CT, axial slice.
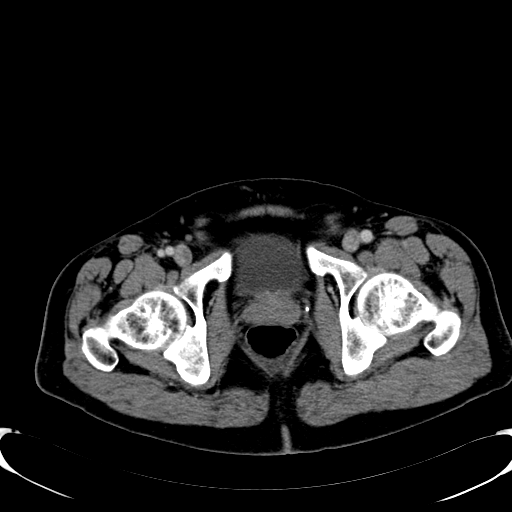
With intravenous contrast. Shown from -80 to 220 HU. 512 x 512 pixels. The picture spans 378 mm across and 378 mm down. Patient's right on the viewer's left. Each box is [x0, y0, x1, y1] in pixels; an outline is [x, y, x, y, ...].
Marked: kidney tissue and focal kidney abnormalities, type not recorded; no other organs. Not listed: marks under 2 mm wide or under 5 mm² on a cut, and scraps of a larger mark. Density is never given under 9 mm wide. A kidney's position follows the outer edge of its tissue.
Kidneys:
The slice lies below the level of the kidney, by roughly 16 cm; no kidney tissue is cut.